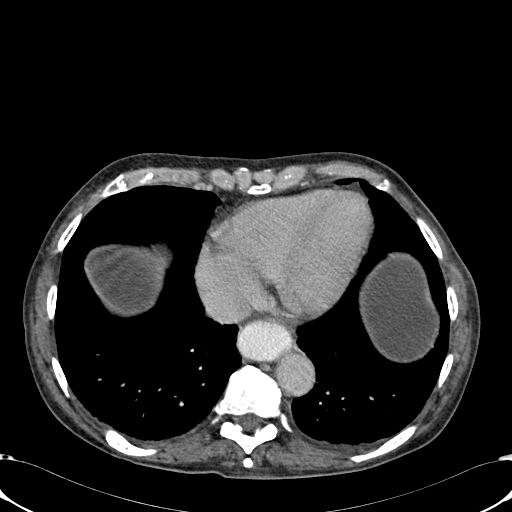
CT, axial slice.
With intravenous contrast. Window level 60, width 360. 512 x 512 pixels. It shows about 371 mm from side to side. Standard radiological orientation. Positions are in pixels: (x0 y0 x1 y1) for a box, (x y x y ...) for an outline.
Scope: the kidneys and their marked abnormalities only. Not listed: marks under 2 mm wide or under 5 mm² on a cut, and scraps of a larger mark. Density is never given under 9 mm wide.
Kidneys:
No kidney is on this slice, which lies roughly 11 cm above the level of the kidneys.